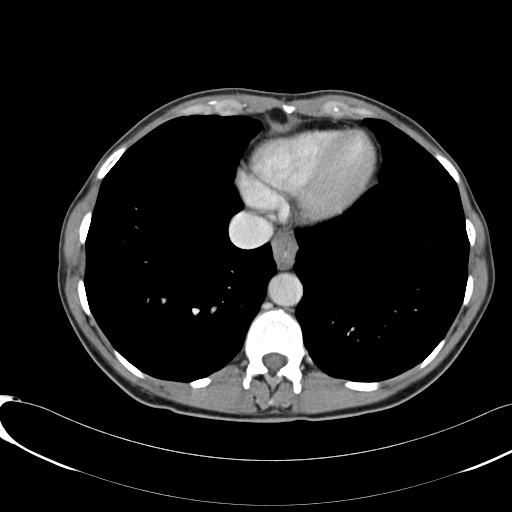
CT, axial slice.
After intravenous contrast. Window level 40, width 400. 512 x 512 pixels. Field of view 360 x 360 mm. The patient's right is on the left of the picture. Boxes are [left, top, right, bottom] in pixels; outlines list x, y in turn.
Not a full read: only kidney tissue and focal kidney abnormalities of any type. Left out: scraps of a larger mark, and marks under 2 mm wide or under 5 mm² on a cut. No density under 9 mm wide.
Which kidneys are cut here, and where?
The slice lies above the level of the kidneys, by roughly 3 cm; no kidney tissue is cut.
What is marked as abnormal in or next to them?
None.